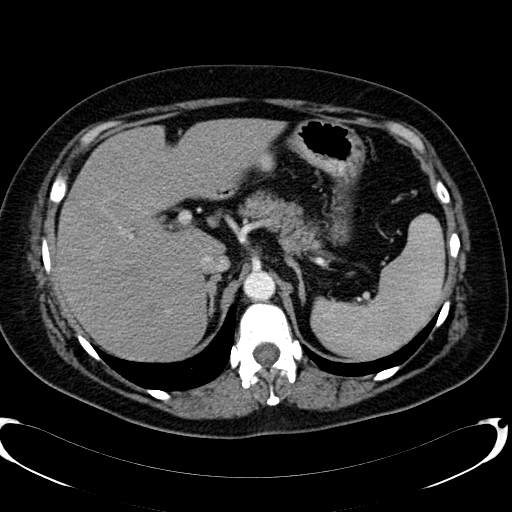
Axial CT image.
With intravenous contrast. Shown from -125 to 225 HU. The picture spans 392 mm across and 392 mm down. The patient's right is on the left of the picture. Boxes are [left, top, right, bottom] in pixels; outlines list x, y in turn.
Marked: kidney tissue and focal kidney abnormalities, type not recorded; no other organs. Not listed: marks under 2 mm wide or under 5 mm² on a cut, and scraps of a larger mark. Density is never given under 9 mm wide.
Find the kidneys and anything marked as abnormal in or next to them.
This slice is less than 3 cm above the level of the kidneys and shows no kidney.